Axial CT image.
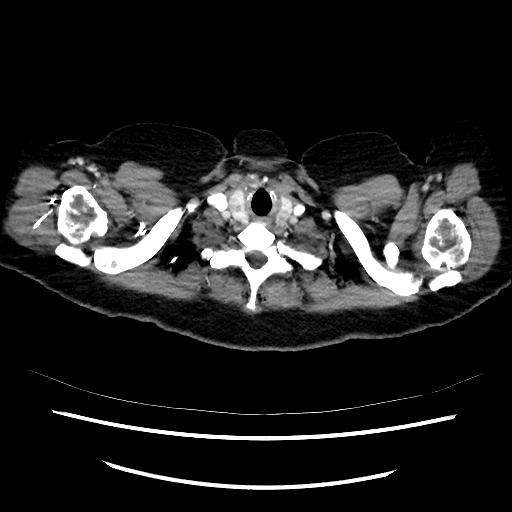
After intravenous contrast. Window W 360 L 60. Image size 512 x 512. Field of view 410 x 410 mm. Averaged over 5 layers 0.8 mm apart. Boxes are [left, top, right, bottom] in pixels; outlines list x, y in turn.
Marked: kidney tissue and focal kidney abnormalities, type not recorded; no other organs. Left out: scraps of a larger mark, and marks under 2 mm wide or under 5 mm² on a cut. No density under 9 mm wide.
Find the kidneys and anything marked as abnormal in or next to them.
The slice lies above the level of the kidneys, by about 26 cm; no kidney tissue is cut.